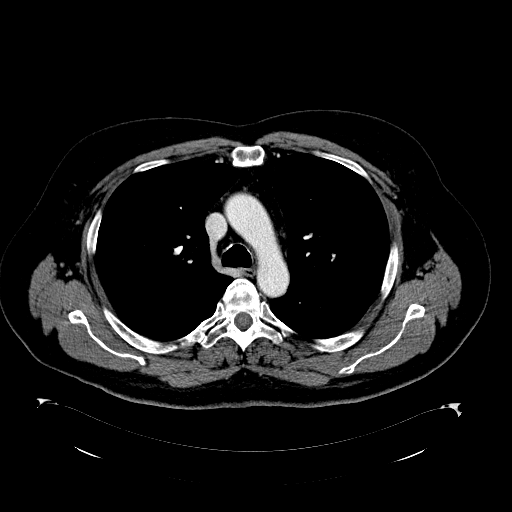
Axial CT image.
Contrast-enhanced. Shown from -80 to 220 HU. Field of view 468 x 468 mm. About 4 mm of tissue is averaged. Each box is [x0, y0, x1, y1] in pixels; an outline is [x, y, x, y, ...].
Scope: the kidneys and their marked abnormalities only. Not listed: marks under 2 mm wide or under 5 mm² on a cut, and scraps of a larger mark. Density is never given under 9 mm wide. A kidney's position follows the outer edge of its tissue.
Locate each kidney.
No kidney is on this slice, which lies roughly 18 cm above the level of the kidneys.
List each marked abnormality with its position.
None.